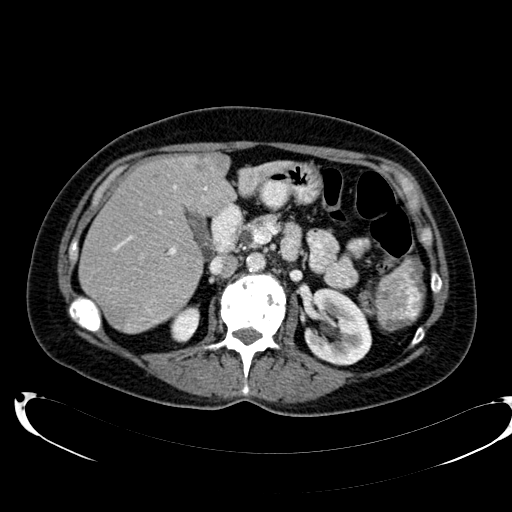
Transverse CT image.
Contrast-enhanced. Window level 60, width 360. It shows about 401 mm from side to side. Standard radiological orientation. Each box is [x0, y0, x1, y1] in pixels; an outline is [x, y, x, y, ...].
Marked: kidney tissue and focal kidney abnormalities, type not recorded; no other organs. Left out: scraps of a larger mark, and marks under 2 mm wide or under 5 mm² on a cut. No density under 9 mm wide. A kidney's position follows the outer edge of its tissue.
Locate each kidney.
Right kidney [171, 307, 201, 342]; the slice crosses its upper pole. Left kidney [304, 287, 373, 367]; the slice crosses its interpolar region.
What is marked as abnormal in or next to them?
No focal abnormality is recorded in either kidney on this cut.